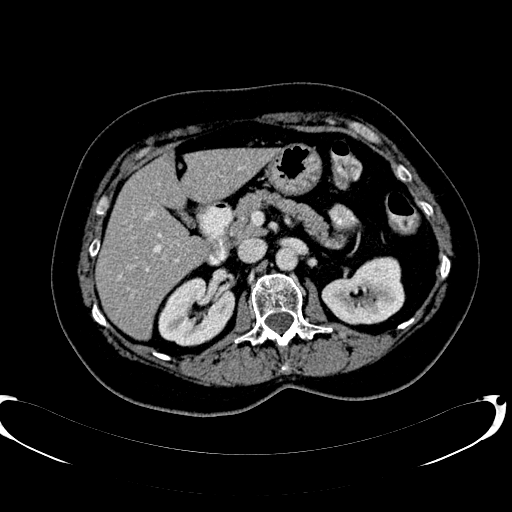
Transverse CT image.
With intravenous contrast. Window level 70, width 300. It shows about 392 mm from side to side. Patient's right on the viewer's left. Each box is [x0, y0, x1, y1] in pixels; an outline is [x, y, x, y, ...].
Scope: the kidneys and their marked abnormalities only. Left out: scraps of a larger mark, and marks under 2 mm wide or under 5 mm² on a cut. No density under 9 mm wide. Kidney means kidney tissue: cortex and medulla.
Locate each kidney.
Right kidney tissue: [157, 276, 237, 348], cut through its middle third. Left kidney tissue: [319, 255, 406, 327].
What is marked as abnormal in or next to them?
No focal abnormality is marked in either kidney on this image.